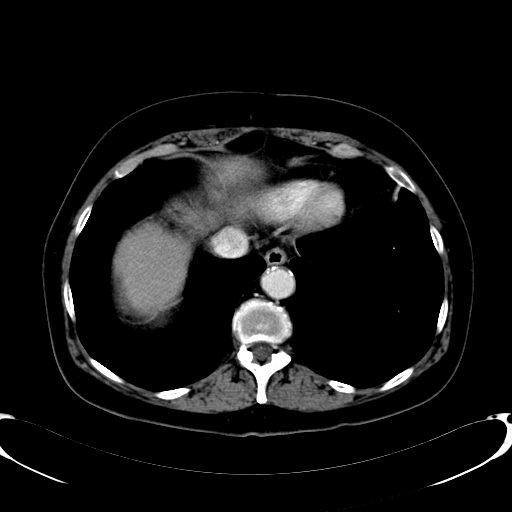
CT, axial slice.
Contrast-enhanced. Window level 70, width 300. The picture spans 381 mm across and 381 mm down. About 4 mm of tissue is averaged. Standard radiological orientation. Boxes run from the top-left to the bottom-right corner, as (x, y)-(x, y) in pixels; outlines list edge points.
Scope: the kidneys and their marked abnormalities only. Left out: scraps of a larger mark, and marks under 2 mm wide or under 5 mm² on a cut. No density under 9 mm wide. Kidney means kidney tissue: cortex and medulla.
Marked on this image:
This slice is roughly 3 cm above the level of the kidney and shows no kidney.